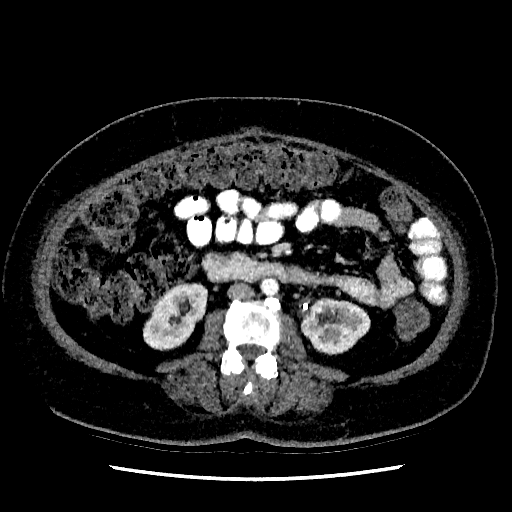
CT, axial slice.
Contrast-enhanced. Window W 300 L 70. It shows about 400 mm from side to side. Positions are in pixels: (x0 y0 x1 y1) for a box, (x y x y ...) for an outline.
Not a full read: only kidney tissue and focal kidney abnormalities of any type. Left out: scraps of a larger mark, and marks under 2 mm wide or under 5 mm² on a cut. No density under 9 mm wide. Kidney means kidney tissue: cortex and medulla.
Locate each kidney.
Right kidney tissue: outline (182 284 204 285 207 291 205 314 200 320 196 322 189 337 179 346 169 349 156 349 151 347 146 342 145 336 143 335 143 330 145 329 146 323 150 319 152 312 154 311 156 302 161 297 164 296 165 293 171 291 177 285). Left kidney tissue: outline (320 300 347 301 361 307 369 316 369 332 363 335 347 351 340 353 325 353 319 351 312 344 311 340 306 337 305 334 302 332 302 321 307 318 311 318 320 321 322 324 331 324 334 322 335 320 332 319 331 316 317 314 313 311 313 305).
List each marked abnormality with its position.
No focal abnormality is marked in either kidney on this image.